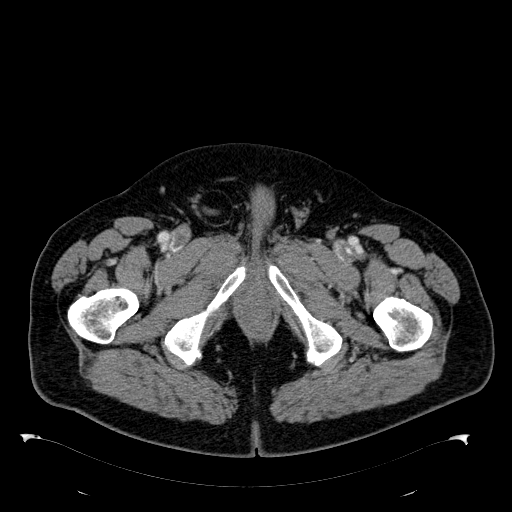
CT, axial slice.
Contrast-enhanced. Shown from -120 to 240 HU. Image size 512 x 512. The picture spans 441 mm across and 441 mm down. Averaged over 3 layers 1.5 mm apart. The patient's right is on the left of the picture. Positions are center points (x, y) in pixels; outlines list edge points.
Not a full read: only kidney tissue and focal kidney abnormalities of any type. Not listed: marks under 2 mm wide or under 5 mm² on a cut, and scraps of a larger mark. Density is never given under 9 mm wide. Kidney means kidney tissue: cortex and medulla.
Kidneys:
The slice lies below the level of the kidneys, by about 23 cm; no kidney tissue is cut.